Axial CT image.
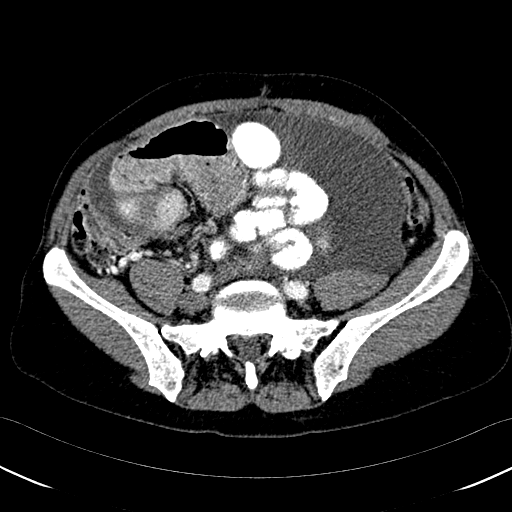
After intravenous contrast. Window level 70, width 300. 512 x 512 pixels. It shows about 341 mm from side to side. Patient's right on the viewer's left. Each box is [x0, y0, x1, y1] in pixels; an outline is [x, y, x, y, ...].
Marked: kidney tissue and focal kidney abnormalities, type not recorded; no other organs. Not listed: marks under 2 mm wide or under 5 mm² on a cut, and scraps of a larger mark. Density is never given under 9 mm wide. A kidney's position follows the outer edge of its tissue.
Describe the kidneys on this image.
No kidney is on this slice, which lies about 8 cm below the level of the kidneys.